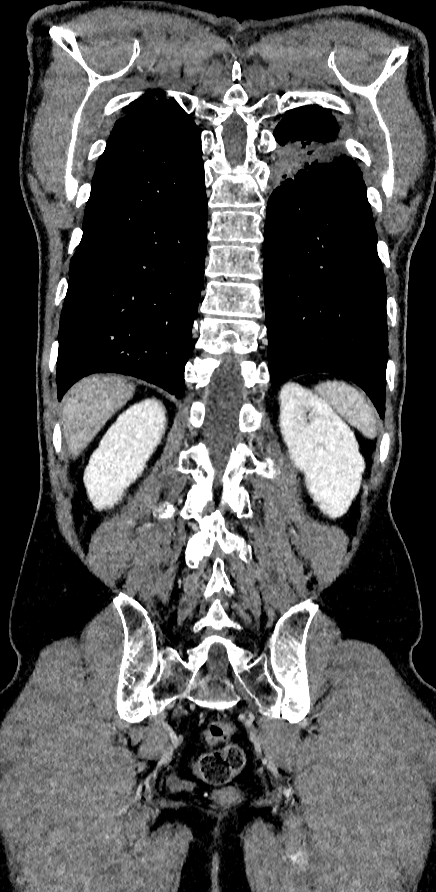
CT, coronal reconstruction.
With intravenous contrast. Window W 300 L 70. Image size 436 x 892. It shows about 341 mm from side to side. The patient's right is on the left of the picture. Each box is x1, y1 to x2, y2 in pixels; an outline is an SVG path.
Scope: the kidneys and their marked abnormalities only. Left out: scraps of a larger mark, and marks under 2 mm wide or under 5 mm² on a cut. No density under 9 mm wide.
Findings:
Right kidney tissue: outline M145 401H158L167 413L166 422L163 425V436L152 449L146 461V464L138 478L126 490L123 491L125 495L108 508H98L95 506V503L88 498L87 485L84 481L87 475L85 471L87 469L88 463L91 460V455L97 452L102 437L107 433L122 414L131 407Z. Left kidney tissue: outline M287 382H295L300 384L312 394L321 399L345 422L350 431L356 437V441L358 444L357 452L362 457V467L364 469L361 474V485L357 488L355 499L348 508L347 512L345 513L339 515H331L328 512H324L322 510L313 498V495L308 486L307 476L301 470V467L297 460L294 458L288 449L286 435L283 431V425L281 423V392L282 387Z.
No lesion is recorded in either kidney on this cut.